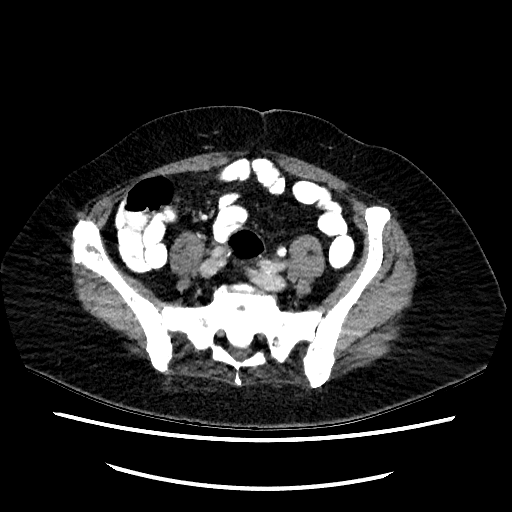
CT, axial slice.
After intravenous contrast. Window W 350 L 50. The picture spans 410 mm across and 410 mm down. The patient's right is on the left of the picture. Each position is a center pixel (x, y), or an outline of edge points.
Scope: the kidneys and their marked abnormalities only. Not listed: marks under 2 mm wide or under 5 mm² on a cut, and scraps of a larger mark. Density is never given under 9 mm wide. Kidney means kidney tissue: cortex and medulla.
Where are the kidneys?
The slice lies below the level of the kidneys, by roughly 3 cm; no kidney tissue is cut.
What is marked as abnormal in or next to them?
None.